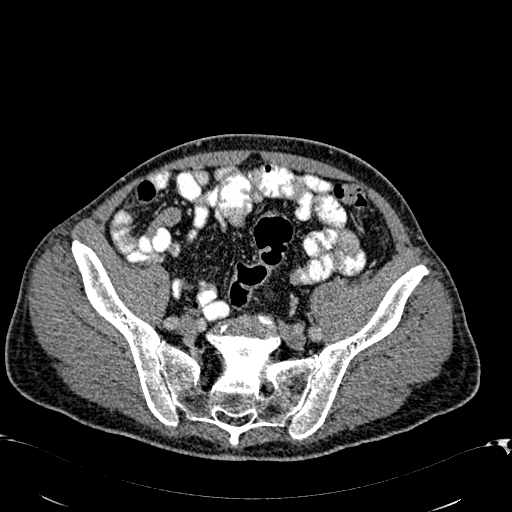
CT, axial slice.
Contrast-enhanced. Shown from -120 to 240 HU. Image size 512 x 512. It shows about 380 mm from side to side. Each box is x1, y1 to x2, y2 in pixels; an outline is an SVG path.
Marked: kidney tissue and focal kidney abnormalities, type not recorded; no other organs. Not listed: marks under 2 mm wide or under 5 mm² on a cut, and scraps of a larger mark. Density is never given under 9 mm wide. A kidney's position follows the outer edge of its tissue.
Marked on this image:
The slice lies below the level of the kidneys, by roughly 3 cm; no kidney tissue is cut.